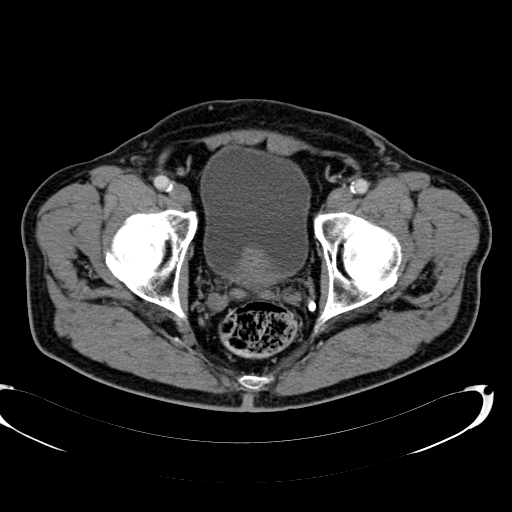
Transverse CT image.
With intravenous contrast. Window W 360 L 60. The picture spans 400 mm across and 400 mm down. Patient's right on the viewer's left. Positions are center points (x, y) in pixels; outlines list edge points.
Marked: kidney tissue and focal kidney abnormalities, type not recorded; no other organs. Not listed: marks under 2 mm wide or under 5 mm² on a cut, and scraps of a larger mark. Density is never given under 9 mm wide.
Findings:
The slice lies below the level of the kidney, by about 15 cm; no kidney tissue is cut.